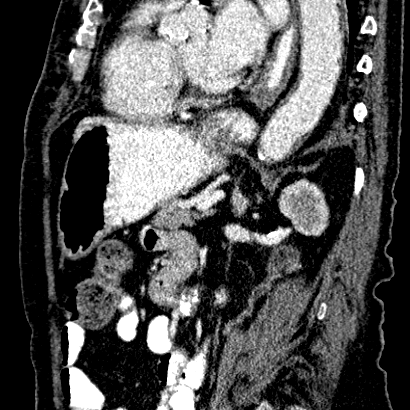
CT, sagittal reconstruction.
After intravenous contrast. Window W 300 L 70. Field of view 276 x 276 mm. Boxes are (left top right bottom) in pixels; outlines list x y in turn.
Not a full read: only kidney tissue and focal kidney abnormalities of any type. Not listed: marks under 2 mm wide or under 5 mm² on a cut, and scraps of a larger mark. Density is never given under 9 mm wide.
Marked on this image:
Left kidney (277 178 331 238).
No focal lesion is recorded in the left kidney on this cut.